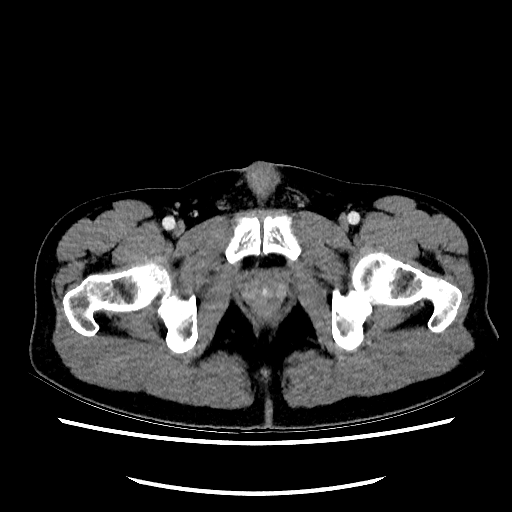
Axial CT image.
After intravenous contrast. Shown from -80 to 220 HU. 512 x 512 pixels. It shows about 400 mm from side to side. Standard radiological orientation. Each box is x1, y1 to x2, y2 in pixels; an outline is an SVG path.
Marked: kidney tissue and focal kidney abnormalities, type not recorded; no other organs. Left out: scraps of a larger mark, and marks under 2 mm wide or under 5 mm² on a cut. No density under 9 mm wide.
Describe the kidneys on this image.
No kidney is on this slice, which lies roughly 21 cm below the level of the kidneys.